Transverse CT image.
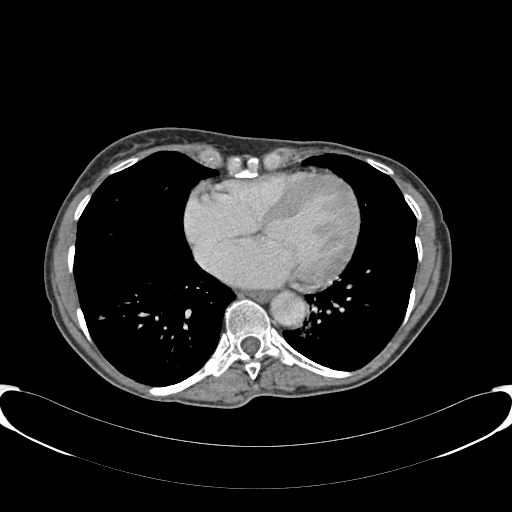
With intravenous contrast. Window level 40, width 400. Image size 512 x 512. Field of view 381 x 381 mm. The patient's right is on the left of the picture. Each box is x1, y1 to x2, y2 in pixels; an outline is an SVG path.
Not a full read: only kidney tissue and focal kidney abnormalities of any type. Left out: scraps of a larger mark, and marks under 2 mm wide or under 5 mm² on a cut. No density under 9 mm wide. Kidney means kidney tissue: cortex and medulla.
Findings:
No kidney is on this slice, which lies about 7 cm above the level of the kidneys.